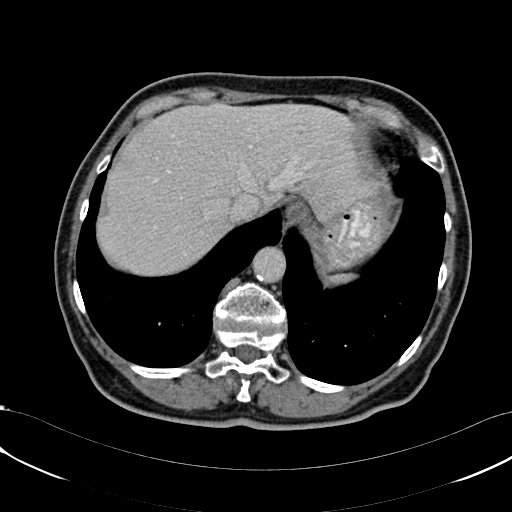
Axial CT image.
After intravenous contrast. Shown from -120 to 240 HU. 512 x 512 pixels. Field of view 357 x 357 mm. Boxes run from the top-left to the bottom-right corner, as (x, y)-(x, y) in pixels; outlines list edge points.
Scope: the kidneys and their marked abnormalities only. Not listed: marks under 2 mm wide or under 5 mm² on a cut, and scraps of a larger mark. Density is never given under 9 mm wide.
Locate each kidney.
No kidney is on this slice, which lies about 6 cm above the level of the kidneys.
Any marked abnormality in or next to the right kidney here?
No.
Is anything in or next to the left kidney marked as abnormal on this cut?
No.